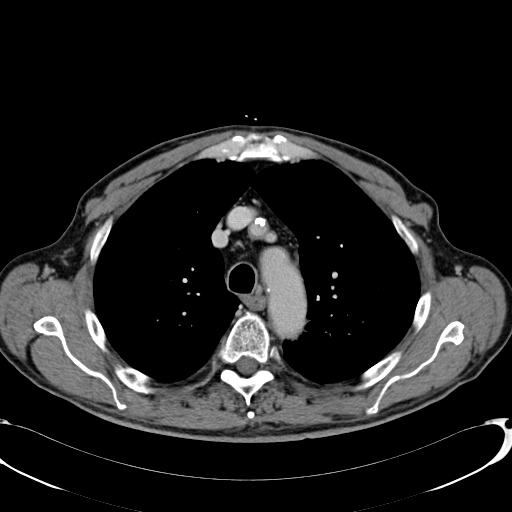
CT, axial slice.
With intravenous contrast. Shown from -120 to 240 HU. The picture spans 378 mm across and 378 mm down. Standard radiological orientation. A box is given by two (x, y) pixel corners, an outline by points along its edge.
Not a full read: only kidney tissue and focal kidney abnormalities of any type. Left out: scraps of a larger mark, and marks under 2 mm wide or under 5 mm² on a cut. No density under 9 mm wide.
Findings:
The slice lies above the level of the kidneys, by roughly 23 cm; no kidney tissue is cut.